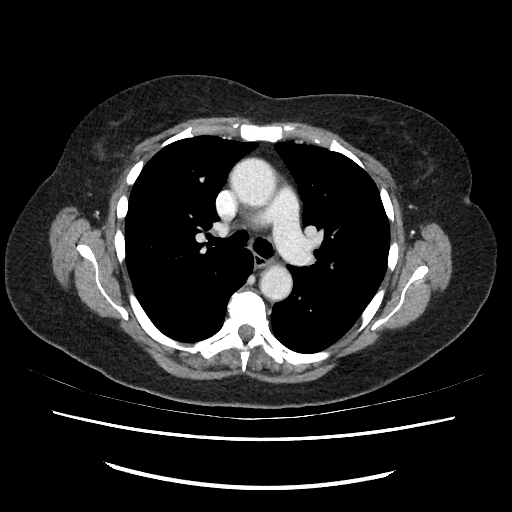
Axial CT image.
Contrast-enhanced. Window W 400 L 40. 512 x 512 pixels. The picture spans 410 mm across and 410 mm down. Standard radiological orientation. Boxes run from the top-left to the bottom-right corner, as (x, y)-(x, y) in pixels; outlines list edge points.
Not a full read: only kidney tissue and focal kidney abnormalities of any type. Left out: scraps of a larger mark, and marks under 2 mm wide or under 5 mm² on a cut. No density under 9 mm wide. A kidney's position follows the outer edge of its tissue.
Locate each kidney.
No kidney is on this slice, which lies about 15 cm above the level of the kidneys.
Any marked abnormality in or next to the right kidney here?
No.
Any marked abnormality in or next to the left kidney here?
No.